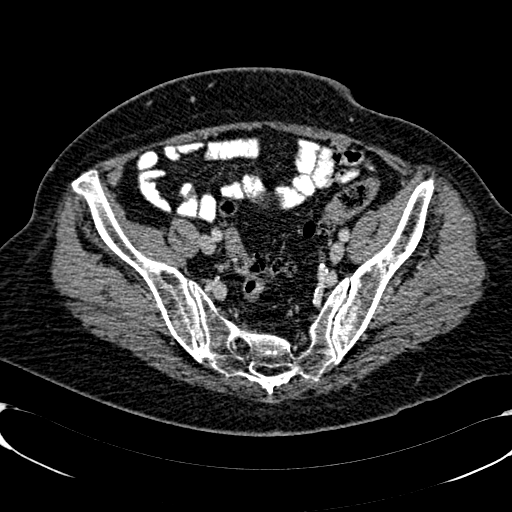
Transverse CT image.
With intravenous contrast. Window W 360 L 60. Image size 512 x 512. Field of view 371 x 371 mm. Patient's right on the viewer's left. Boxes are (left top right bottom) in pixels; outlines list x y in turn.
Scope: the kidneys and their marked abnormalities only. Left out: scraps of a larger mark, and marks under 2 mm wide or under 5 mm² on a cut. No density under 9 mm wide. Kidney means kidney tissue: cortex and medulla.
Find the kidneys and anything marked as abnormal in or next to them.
The slice lies below the level of the kidneys, by roughly 9 cm; no kidney tissue is cut.